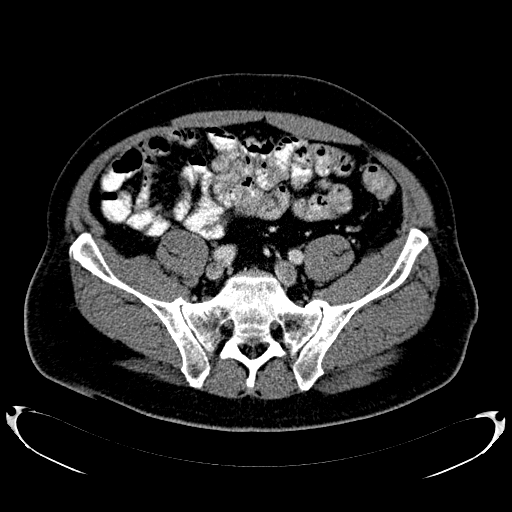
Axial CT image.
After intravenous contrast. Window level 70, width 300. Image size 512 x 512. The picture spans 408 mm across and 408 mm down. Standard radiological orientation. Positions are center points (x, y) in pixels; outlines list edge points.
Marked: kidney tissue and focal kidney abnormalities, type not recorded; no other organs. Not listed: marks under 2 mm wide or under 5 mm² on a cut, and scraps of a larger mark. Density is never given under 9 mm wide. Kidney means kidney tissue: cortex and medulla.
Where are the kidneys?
This slice is roughly 4 cm below the level of the kidneys and shows no kidney.
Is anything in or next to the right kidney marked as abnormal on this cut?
No.
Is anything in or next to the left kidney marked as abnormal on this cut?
No.